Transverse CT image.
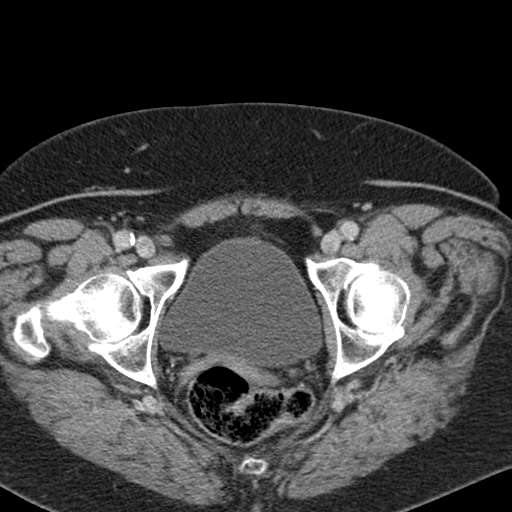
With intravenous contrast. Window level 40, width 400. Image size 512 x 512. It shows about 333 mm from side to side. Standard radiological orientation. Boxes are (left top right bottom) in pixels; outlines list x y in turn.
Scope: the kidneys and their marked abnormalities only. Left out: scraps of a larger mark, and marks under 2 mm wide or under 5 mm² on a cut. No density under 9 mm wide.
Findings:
The slice lies below the level of the kidneys, by about 15 cm; no kidney tissue is cut.